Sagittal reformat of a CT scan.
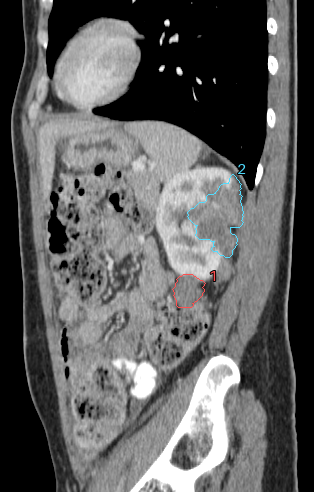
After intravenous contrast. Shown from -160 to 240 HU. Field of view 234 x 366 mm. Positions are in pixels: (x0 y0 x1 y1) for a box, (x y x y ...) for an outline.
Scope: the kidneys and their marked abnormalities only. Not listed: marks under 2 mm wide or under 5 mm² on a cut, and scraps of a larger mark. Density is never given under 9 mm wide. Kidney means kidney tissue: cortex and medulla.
Left kidney tissue: outline (197 167 220 167 222 169 228 169 233 172 231 177 231 185 222 186 220 191 215 196 208 197 208 202 206 204 200 204 189 213 191 214 190 218 196 224 199 224 197 228 199 230 197 235 198 236 200 238 210 238 212 240 216 240 216 248 213 249 215 250 218 250 222 254 230 257 228 264 225 264 225 262 222 260 220 262 220 270 208 278 199 278 191 274 187 274 182 276 172 268 168 260 168 253 163 244 163 239 157 230 156 224 158 204 163 193 164 186 167 184 171 177 174 177 179 173 190 171).
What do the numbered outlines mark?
1. The left kidney has an abnormality of 25 x 21 mm, attenuation near 50 HU, darker than the nearby kidney tissue (about 165 HU).
2. Abnormality of the left kidney, posterior part, 60 x 40 mm, attenuation near 60 HU, darker than the nearby kidney tissue (about 120 HU).
Marked but not outlined on the picture:
The left kidney has an abnormality of 16 x 9 mm, at (219 259 232 283); about 70 HU inside, lower than the kidney tissue beside it (about 165 HU).